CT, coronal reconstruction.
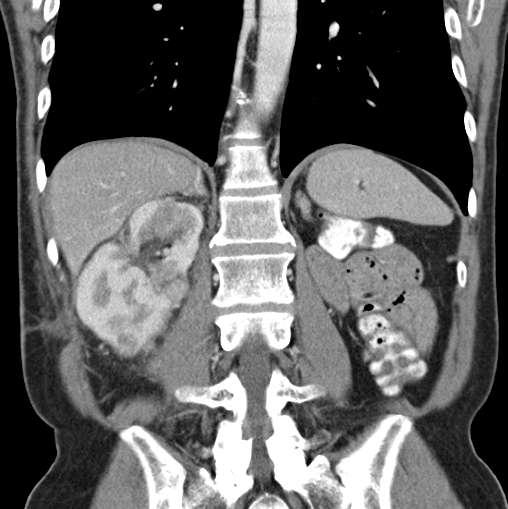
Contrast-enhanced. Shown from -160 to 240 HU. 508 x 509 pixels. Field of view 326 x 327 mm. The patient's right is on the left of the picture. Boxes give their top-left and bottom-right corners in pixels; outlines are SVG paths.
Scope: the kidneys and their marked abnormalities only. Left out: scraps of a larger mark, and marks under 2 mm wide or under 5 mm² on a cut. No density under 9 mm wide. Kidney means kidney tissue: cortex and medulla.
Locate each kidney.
Right kidney tissue: outline M156 199H173L191 205L200 212L204 219V227L200 234L199 247L191 264L187 268L186 279L180 275L174 273L176 270L173 268L177 263L176 262L165 260L173 244L171 241H148L129 258L131 263L143 269L153 268V275L155 278L153 283L154 286L161 290L164 295L170 300L176 303L166 312V321L159 331L156 339L154 341H148L146 343V347L141 346L131 335L120 336L118 338L120 344L117 346L101 337L81 320L77 311V288L85 268L101 247L108 242H117L124 240L129 233L131 217L142 205Z. The left renal fossa holds no kidney.
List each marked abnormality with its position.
- The right kidney has a focal lesion of 18 x 6 mm, at x1=109 y1=318 x2=139 y2=329.
- Focal lesion of the right kidney, outline M126 334L127 335H133L139 343V348L132 355H121L117 353L118 346L120 343L118 337Z; seen only at its margin on this cut.
- The right kidney has a focal lesion of 30 x 21 mm, medial mid portion, outline M161 261L177 262V265L173 268L176 271L173 272L181 275L189 283L187 293L179 302H173L169 300L163 295L160 290L153 286L155 279L153 276L154 270L151 268V264L158 263Z; attenuation near 80 HU, lower than the kidney tissue beside it (about 140 HU).
- Focal lesion of the right kidney, at x1=160 y1=202 x2=172 y2=208; only its edge is cut here.